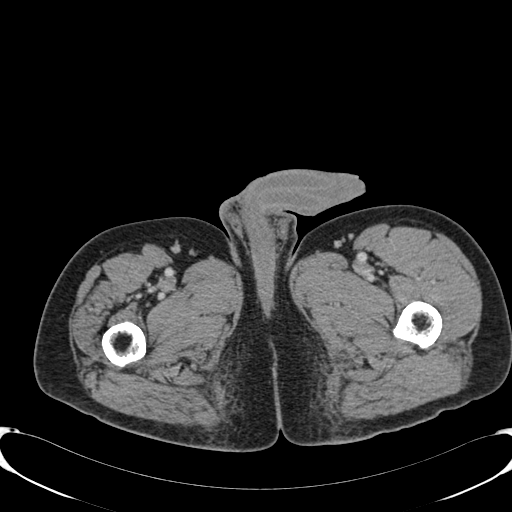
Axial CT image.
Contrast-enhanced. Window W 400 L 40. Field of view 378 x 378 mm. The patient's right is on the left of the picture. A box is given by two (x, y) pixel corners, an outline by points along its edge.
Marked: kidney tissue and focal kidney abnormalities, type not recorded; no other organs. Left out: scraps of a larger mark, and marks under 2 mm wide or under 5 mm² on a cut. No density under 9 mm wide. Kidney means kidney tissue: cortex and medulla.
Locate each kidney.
This slice is about 22 cm below the level of the kidney and shows no kidney.
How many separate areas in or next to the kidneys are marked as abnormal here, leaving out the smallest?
None.